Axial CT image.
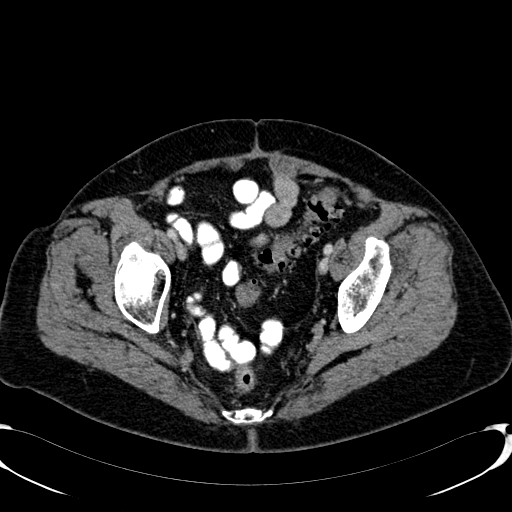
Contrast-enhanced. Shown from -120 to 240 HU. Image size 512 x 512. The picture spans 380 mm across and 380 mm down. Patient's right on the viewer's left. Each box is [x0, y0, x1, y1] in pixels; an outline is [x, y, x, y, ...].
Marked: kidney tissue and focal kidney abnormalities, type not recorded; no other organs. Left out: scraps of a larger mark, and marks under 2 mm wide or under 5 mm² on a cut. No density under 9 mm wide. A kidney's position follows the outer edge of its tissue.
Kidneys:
No kidney is on this slice, which lies about 12 cm below the level of the kidneys.